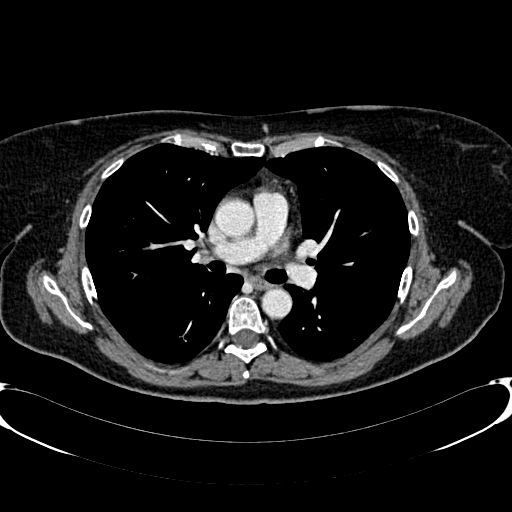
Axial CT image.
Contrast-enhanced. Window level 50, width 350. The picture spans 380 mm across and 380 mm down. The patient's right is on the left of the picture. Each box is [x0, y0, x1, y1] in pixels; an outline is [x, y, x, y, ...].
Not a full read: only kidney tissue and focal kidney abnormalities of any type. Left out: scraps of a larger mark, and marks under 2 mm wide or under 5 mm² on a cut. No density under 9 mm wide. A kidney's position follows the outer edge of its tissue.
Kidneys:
The slice lies above the level of the kidney, by about 16 cm; no kidney tissue is cut.